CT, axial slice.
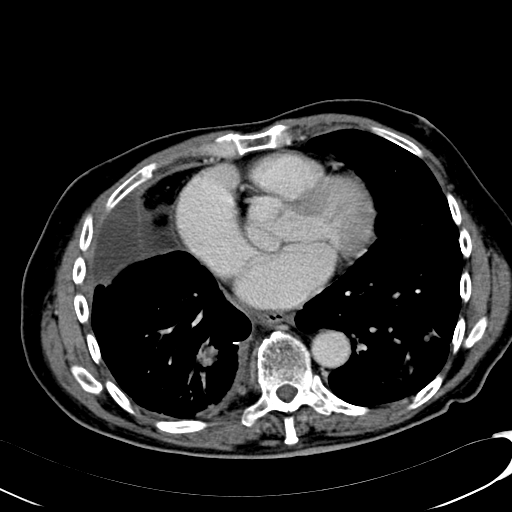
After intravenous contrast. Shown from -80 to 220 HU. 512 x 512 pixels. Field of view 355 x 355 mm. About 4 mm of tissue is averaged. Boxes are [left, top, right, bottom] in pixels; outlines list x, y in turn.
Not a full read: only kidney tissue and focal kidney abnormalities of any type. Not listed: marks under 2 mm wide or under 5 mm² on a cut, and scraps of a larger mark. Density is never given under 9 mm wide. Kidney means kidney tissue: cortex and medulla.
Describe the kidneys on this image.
No kidney is on this slice, which lies about 9 cm above the level of the kidneys.